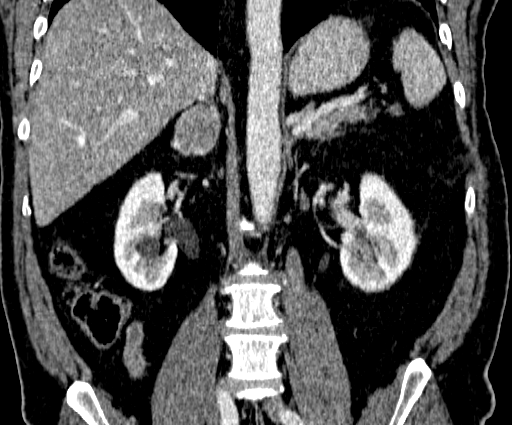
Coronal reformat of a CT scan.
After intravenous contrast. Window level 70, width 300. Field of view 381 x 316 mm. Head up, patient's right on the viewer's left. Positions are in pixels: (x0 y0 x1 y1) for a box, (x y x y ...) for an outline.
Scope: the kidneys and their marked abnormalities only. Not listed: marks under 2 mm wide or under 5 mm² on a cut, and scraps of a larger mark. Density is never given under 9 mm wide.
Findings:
Right kidney tissue: (112 170 179 294). The left renal parenchyma is at (338 171 419 296).
No focal lesion is recorded in either kidney on this cut.